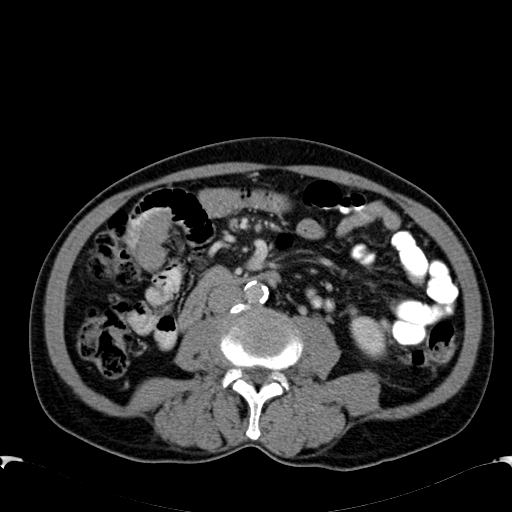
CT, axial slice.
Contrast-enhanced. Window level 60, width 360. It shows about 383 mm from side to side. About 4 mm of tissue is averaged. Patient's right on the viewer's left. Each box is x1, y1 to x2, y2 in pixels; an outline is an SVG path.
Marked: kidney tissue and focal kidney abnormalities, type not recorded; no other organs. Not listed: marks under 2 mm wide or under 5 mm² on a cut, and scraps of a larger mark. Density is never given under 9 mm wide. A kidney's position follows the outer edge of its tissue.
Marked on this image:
The right kidney is not seen on this cut. Left kidney tissue: outline M360 317H369L379 324L385 338V352L382 356L379 357L368 355L362 352L357 345L352 335L351 326L353 321Z, cut through its lower pole.
The left kidney shows no marked abnormality here.